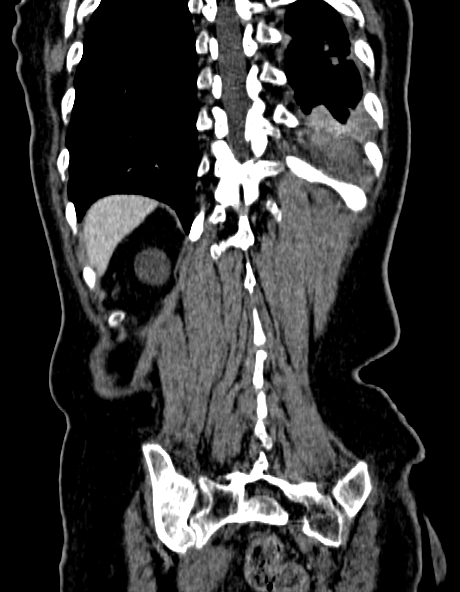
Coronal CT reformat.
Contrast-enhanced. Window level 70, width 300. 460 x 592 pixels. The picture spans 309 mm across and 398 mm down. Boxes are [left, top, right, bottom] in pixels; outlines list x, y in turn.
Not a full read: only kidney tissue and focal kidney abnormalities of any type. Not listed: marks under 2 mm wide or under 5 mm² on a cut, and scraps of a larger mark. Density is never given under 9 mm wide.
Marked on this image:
On the right, this cut meets only the abnormality; it joins the kidney tissue on other slices. The left kidney is not seen on this cut.
The right kidney has an abnormality of 28 x 24 mm, at [133, 247, 172, 289]; average density 10 HU, close to water in density.